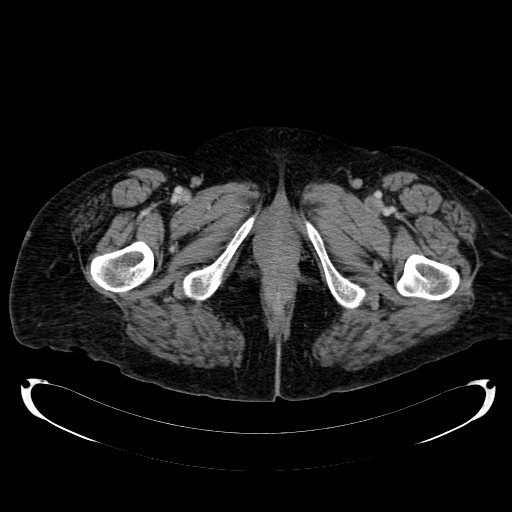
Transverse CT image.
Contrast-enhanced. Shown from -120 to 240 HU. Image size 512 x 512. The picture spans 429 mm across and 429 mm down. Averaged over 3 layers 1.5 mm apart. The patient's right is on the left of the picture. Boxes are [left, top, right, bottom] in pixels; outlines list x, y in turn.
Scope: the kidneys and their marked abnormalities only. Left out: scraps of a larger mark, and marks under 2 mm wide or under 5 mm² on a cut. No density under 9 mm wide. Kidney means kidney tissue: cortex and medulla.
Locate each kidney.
The slice lies below the level of the kidney, by roughly 22 cm; no kidney tissue is cut.
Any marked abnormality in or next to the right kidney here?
No.
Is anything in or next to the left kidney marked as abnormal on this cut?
No.